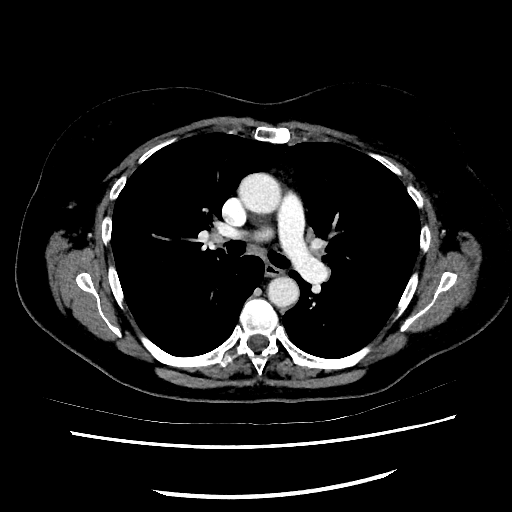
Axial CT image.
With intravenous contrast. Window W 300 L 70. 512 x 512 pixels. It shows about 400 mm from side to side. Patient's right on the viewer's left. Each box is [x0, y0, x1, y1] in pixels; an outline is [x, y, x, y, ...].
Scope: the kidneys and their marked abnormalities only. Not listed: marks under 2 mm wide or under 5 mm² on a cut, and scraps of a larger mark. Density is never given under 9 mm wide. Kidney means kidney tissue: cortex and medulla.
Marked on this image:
This slice is roughly 14 cm above the level of the kidneys and shows no kidney.